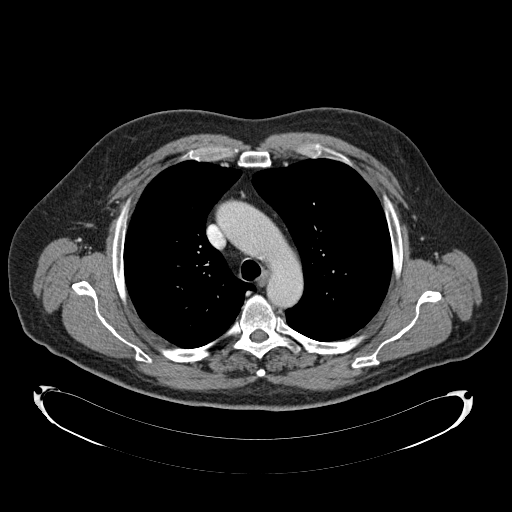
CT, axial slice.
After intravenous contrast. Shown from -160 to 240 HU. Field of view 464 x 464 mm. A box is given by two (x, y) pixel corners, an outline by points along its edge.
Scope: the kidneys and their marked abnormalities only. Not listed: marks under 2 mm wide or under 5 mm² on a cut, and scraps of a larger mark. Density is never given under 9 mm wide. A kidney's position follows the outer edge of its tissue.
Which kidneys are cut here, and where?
The slice lies above the level of the kidneys, by about 21 cm; no kidney tissue is cut.
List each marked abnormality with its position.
None.